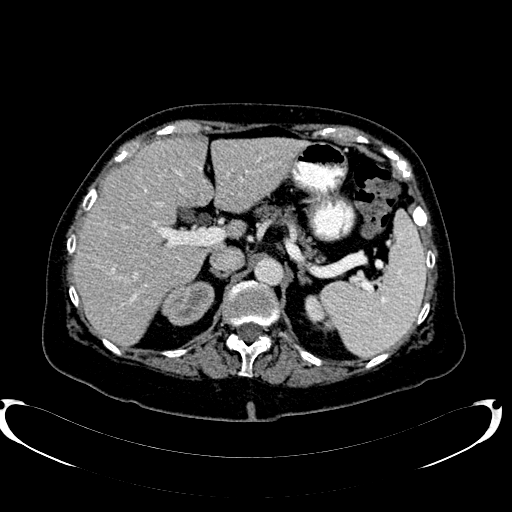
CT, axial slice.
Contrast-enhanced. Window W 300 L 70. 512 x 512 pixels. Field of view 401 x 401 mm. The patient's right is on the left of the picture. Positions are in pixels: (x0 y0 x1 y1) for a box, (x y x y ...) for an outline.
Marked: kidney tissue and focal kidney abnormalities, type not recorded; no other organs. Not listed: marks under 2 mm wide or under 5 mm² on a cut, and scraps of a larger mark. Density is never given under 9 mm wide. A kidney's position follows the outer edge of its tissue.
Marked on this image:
Right kidney tissue: outline (198 281 207 282 213 287 213 291 215 292 213 303 209 306 207 312 203 315 202 318 196 320 193 323 186 324 185 326 175 326 170 322 170 320 165 315 162 314 163 301 165 300 167 295 177 287 181 285 189 285 190 283); the slice crosses its upper pole. Left kidney tissue: outline (309 295 317 296 317 298 321 303 322 308 333 323 332 331 324 330 320 323 313 323 311 320 306 317 304 303 305 302 305 297), at the level of its upper pole.
No focal abnormality is marked in either kidney on this image.